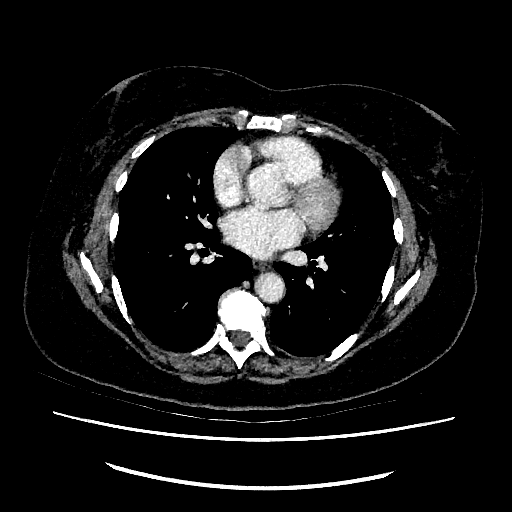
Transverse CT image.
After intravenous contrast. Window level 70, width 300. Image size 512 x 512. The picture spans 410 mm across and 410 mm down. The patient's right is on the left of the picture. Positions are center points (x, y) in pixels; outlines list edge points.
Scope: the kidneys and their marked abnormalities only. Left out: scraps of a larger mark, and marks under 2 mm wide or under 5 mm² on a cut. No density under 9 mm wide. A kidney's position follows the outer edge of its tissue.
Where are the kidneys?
The slice lies above the level of the kidneys, by about 11 cm; no kidney tissue is cut.
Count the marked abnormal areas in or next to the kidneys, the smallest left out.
None.